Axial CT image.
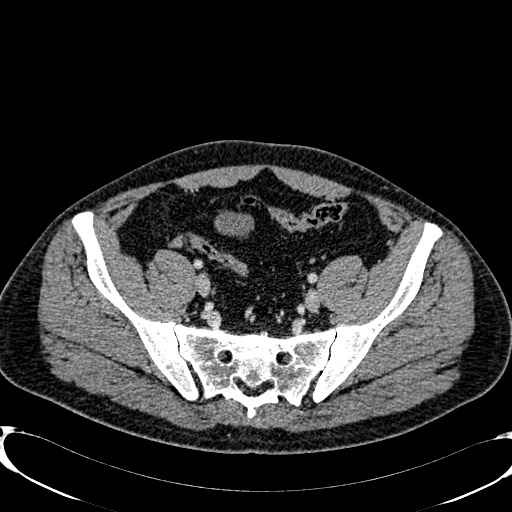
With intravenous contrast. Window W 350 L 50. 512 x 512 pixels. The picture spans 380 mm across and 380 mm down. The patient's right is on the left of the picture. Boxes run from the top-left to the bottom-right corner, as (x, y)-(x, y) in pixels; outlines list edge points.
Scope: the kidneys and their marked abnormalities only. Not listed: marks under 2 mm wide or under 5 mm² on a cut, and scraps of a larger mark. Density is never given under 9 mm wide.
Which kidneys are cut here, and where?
No kidney is on this slice, which lies roughly 14 cm below the level of the kidneys.
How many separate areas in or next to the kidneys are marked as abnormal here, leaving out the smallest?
None.